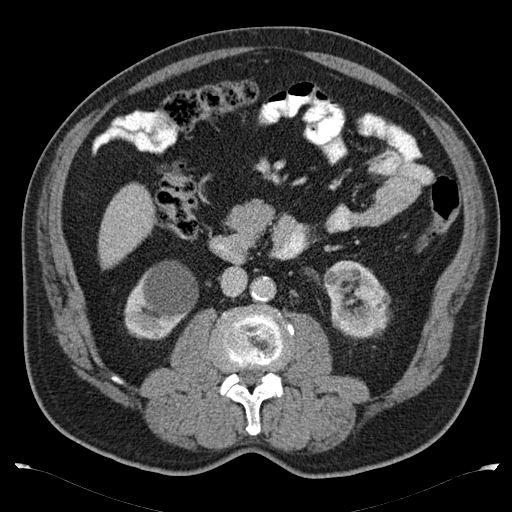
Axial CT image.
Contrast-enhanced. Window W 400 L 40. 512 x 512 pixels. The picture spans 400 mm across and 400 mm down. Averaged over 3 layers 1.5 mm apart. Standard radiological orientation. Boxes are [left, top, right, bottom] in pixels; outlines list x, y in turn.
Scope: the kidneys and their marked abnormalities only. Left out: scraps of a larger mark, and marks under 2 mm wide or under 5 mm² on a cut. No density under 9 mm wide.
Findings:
Right kidney tissue: outline [148, 270, 149, 272, 143, 285, 143, 294, 147, 302, 147, 305, 152, 310, 162, 315, 173, 315, 187, 312, 186, 316, 180, 320, 164, 338, 157, 340, 148, 340, 132, 334, 127, 329, 126, 322, 124, 320, 125, 315, 127, 314, 125, 313, 125, 309, 128, 298, 136, 287, 139, 279], at the level of its lower pole. Left kidney tissue: outline [339, 261, 356, 262, 369, 269, 378, 279, 378, 281, 387, 293, 387, 296, 383, 297, 383, 301, 389, 305, 387, 310, 388, 320, 384, 328, 379, 326, 374, 328, 372, 330, 372, 335, 368, 338, 356, 339, 343, 334, 332, 320, 332, 299, 329, 296, 328, 290, 326, 289, 324, 283, 329, 285, 333, 285, 338, 281, 338, 276, 333, 271, 329, 270].
Focal lesion of the right kidney, anteromedial part, 45 by 43 mm, outline [169, 259, 179, 261, 190, 270, 198, 284, 199, 298, 195, 307, 188, 312, 174, 315, 161, 315, 151, 310, 147, 306, 147, 303, 143, 295, 143, 284, 149, 271, 153, 267, 162, 261]; attenuation near 10 HU, close to water in density.
11 by 11 mm focal lesion of the left kidney, anteromedial part, at [324, 270, 340, 286]; attenuation near 35 HU, hypodense to the adjacent parenchyma (85 HU).
The left kidney has a focal lesion of 6 by 5 mm, anterior part, at [352, 269, 361, 277].
Focal lesion of the left kidney, at [371, 325, 385, 338]; only its edge is cut here.
Left renal focal lesion, at [376, 302, 383, 310]; under 5 mm on this cut.
Focal lesion of the left kidney, lateral part, 7 by 7 mm, at [382, 295, 392, 305].